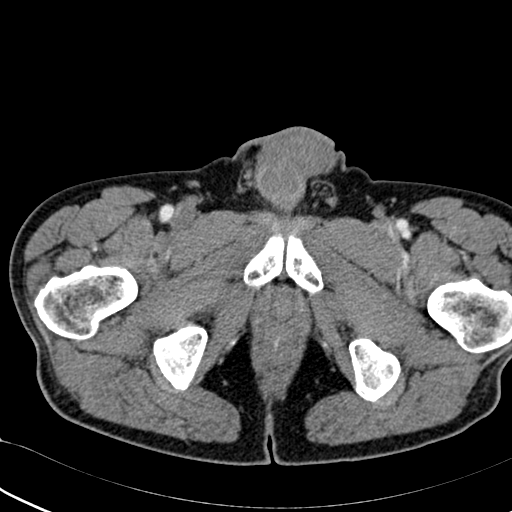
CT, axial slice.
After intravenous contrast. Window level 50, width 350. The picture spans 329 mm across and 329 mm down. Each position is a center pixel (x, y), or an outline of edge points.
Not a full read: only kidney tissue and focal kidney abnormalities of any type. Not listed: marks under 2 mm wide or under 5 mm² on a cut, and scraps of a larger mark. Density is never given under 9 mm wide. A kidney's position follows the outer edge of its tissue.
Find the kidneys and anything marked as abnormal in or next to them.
No kidney is on this slice, which lies about 22 cm below the level of the kidney.